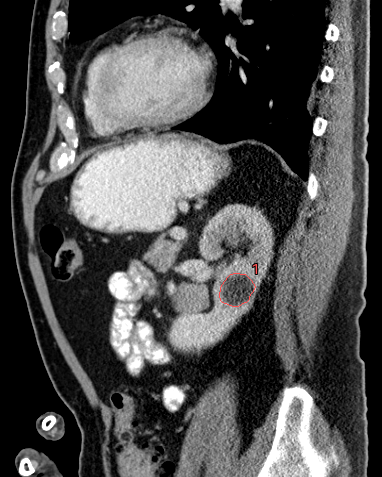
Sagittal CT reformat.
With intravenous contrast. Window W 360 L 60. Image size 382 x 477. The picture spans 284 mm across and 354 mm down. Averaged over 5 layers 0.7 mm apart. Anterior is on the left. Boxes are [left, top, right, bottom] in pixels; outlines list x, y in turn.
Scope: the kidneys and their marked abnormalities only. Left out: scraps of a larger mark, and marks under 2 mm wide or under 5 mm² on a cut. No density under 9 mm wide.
Left kidney tissue: outline [230, 205, 242, 205, 258, 210, 267, 220, 273, 235, 272, 258, 269, 267, 255, 294, 250, 309, 230, 329, 224, 337, 214, 344, 201, 349, 193, 349, 187, 351, 174, 349, 170, 342, 170, 331, 176, 319, 179, 317, 188, 317, 205, 314, 211, 311, 215, 304, 214, 285, 223, 275, 223, 271, 233, 262, 242, 257, 247, 256, 249, 253, 250, 242, 245, 236, 242, 235, 225, 241, 222, 244, 223, 254, 216, 260, 210, 261, 203, 258, 199, 252, 200, 239, 211, 219, 219, 211].
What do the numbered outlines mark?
1. Lesion of the left kidney, middle third, 26 mm, mean about -10 HU, lower than the kidney tissue beside it (about 105 HU).